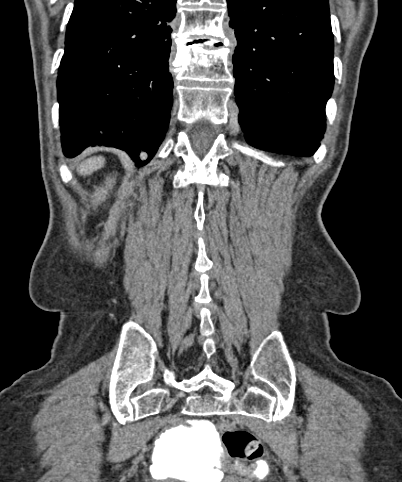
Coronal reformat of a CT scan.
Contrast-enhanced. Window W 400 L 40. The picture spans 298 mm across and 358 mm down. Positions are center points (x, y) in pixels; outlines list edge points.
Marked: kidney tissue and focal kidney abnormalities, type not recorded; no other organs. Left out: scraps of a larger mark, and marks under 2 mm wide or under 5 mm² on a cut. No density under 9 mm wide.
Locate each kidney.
No right kidney tissue is outlined on this cut, only the focal lesion. No left kidney on this image.
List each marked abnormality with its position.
- Focal lesion of the right kidney, at center (96, 197); seen only at its margin on this cut.